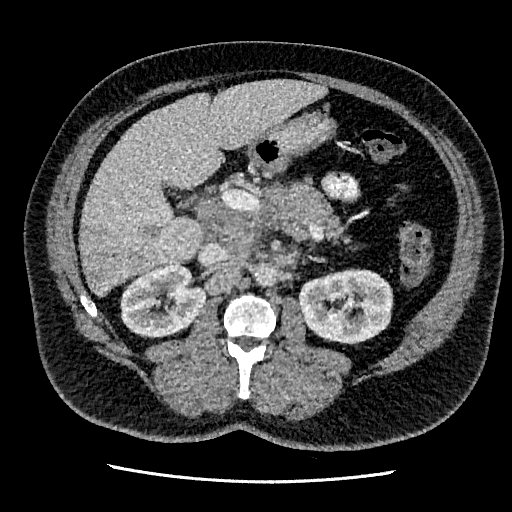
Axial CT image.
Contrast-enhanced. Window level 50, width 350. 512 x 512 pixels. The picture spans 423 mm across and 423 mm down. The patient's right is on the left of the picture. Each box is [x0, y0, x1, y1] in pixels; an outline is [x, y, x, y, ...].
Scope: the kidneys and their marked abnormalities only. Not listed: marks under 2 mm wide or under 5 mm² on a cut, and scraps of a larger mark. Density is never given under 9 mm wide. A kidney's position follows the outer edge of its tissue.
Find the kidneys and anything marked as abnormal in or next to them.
The right renal parenchyma is at [119, 263, 207, 339]. Left kidney tissue: [297, 268, 395, 346].
No focal abnormality is marked in the left kidney on this image.